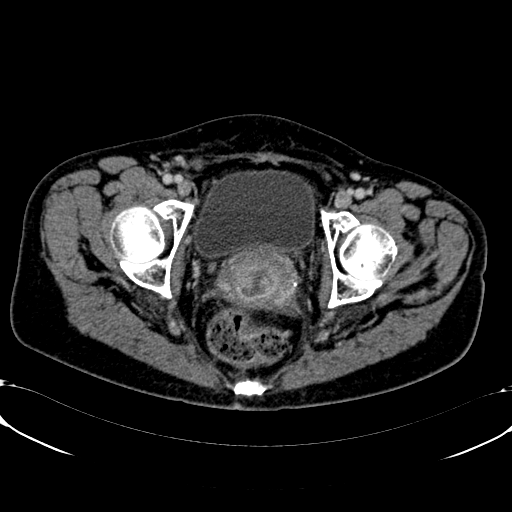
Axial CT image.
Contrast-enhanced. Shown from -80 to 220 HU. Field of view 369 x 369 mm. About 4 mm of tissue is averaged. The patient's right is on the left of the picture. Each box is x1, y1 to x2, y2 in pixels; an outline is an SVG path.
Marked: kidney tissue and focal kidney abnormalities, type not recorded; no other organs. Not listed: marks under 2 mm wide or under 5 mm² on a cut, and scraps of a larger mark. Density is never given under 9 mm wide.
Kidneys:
The slice lies below the level of the kidneys, by roughly 15 cm; no kidney tissue is cut.